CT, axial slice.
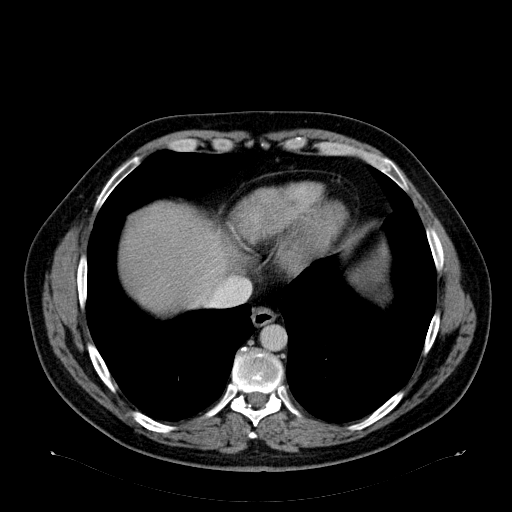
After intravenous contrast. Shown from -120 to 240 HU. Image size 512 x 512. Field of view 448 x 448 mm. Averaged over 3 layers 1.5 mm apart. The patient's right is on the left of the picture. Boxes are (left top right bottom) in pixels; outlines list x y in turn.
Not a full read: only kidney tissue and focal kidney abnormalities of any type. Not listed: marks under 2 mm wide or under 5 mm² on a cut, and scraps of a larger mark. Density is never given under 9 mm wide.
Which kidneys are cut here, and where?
The slice lies above the level of the kidneys, by roughly 7 cm; no kidney tissue is cut.
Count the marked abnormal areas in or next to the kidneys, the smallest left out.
None.